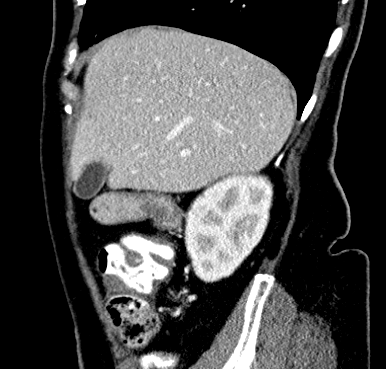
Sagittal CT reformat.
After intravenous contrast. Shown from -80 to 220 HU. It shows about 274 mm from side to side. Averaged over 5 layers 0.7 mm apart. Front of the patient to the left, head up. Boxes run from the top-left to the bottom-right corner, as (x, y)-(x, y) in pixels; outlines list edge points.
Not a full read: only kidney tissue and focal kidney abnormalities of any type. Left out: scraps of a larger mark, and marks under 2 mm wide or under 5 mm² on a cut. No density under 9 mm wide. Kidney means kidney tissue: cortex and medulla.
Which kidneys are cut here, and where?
Right kidney (184, 174)-(274, 284).
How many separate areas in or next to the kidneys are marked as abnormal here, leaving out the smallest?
None.
The right kidney shows no marked focal lesion here.